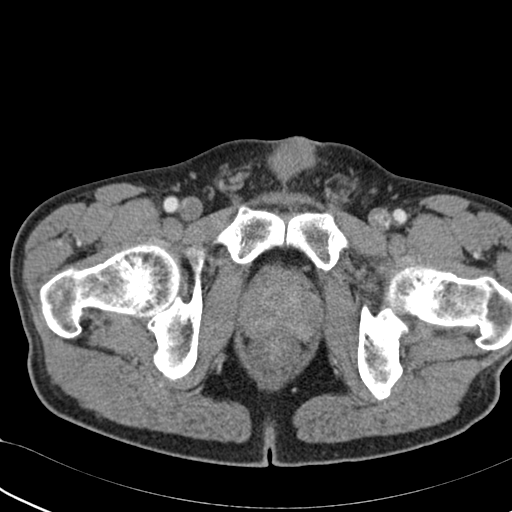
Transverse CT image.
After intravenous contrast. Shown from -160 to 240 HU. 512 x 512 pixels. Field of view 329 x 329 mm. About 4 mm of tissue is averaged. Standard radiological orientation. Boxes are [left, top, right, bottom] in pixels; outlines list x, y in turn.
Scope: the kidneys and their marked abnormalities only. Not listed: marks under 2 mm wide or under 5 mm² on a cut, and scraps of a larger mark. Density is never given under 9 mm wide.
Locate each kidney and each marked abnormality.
The slice lies below the level of the kidney, by roughly 20 cm; no kidney tissue is cut.